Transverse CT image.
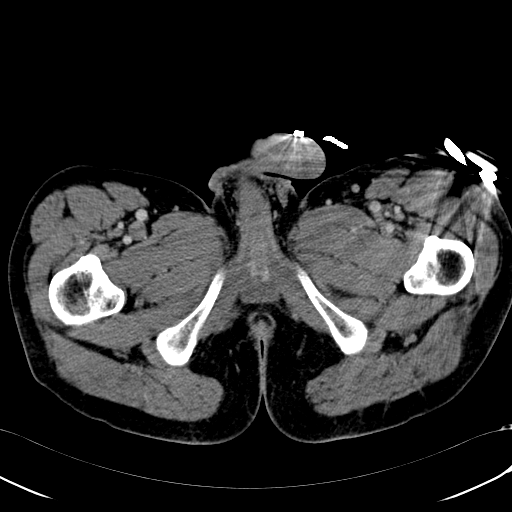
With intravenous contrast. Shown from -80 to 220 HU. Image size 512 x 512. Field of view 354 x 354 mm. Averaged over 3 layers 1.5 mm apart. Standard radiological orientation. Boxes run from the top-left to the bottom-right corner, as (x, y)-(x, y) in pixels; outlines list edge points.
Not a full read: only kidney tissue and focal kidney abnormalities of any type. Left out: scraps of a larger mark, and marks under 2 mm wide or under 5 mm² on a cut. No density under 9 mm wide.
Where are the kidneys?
The slice lies below the level of the kidneys, by roughly 23 cm; no kidney tissue is cut.
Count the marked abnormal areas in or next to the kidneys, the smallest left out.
None.